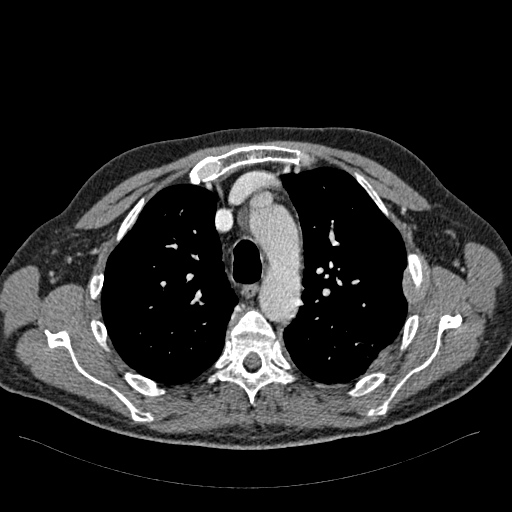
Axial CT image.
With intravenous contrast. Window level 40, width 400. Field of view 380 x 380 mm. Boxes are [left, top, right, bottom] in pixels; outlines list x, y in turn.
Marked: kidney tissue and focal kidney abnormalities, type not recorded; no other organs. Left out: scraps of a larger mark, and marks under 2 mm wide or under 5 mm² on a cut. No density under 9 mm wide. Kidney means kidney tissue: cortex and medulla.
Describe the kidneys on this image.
The slice lies above the level of the kidneys, by about 20 cm; no kidney tissue is cut.